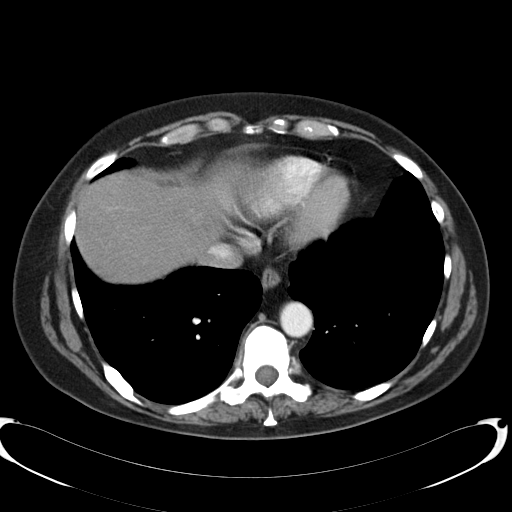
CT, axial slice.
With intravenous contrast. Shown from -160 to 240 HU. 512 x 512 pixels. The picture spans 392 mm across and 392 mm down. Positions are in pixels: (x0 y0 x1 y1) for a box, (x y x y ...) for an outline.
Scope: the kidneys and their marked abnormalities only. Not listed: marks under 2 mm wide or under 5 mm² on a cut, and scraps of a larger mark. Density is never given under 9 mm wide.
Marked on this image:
This slice is roughly 8 cm above the level of the kidneys and shows no kidney.